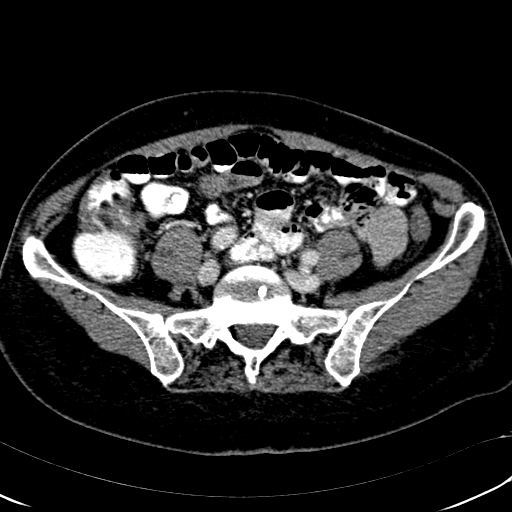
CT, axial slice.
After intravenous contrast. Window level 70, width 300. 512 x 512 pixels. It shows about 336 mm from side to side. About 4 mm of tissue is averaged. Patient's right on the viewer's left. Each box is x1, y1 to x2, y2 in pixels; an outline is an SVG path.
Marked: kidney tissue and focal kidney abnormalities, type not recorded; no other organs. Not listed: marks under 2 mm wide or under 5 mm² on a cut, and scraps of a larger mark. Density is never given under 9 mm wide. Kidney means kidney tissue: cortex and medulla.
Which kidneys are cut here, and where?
No kidney is on this slice, which lies roughly 5 cm below the level of the kidneys.
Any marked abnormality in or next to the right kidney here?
No.
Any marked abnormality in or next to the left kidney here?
No.